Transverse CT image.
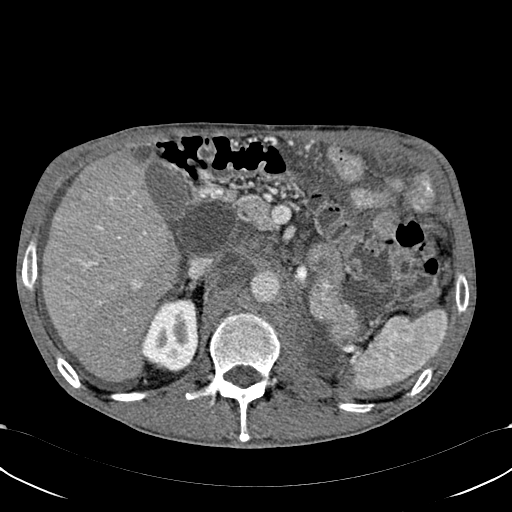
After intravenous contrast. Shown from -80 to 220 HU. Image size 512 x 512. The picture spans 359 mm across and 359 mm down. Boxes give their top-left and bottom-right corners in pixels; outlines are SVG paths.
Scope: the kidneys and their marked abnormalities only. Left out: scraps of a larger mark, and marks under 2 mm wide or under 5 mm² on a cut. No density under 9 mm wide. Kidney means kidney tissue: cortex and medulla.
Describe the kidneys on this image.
Right kidney tissue: outline M185 301L191 302L194 305L195 314L197 315V347L195 348L193 358L191 359L190 365L188 367L181 369L165 368L162 365L158 364L157 362L151 361L149 358L145 357L143 354L144 338L147 334L148 329L150 328L151 321L153 320L155 314L160 310V308L163 305L174 304L175 302Z, at the level of its upper pole. The left kidney is not seen on this cut.
The right kidney shows no marked focal abnormality here.